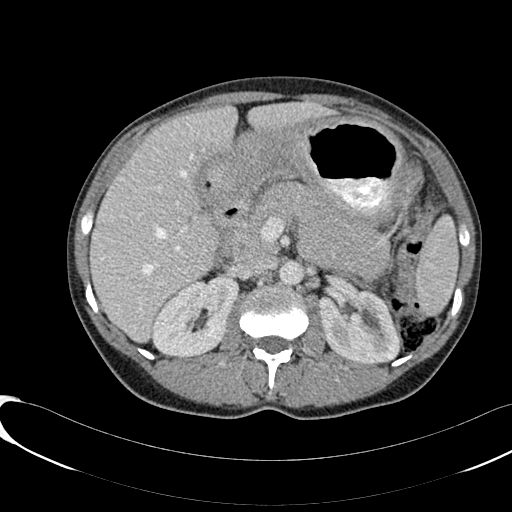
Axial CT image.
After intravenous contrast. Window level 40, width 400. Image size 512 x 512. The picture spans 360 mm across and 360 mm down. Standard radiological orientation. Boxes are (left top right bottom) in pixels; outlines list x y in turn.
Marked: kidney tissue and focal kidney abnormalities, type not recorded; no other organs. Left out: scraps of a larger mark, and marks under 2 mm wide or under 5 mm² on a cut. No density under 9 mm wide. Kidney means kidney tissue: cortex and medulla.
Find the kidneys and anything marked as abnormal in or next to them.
Right kidney (150 275 240 359), cut through its mid portion. Left kidney (317 290 402 366); the slice crosses its mid portion.
No focal abnormality is marked in either kidney on this image.